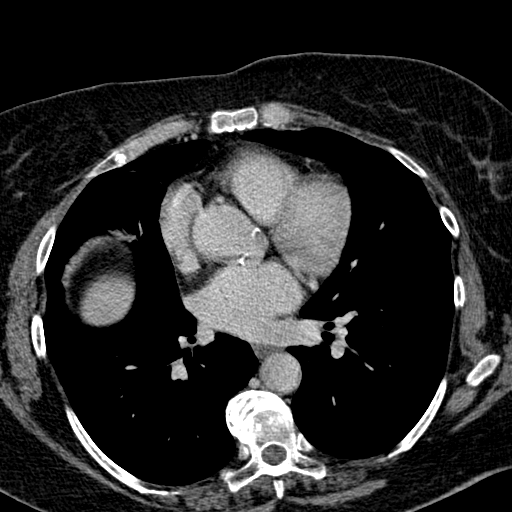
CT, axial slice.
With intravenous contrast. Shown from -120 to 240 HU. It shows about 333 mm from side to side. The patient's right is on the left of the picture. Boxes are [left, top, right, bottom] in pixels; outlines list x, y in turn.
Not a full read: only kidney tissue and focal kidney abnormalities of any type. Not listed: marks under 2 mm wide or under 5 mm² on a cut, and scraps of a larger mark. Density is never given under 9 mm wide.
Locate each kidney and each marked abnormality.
The slice lies above the level of the kidneys, by about 12 cm; no kidney tissue is cut.